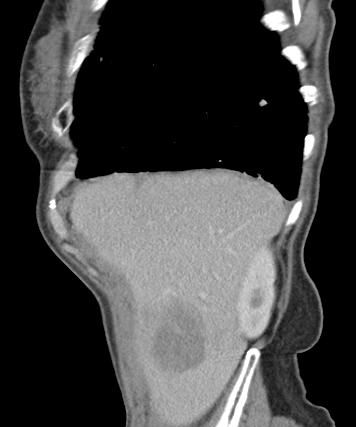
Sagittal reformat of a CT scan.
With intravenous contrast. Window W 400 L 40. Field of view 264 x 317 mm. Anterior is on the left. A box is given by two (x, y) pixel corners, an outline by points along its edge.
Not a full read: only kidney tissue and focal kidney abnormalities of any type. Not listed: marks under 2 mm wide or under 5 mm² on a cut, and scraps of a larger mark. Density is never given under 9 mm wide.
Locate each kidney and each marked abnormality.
Right kidney (236, 248)-(277, 340).
Right renal focal abnormality, at (268, 243)-(278, 250); seen only at its margin on this cut.